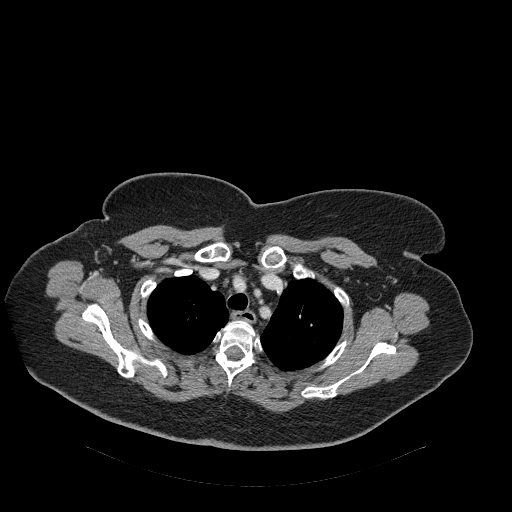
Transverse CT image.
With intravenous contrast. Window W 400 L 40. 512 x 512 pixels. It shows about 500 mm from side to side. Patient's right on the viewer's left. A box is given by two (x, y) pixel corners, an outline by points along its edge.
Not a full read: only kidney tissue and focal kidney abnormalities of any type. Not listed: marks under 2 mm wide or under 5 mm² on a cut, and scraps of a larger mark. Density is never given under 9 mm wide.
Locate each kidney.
The slice lies above the level of the kidneys, by about 21 cm; no kidney tissue is cut.
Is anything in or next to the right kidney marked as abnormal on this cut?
No.
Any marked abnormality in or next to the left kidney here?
No.